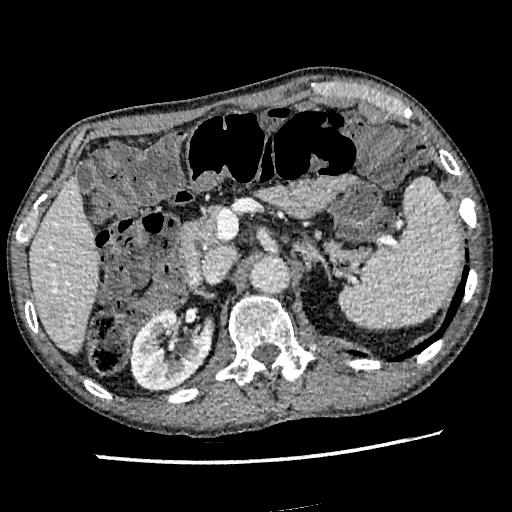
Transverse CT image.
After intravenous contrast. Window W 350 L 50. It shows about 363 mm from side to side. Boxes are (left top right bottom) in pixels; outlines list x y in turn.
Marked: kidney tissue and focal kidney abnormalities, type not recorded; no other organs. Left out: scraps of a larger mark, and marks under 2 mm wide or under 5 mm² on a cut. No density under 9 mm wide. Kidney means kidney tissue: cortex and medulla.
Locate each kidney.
Right kidney (129 309 214 393); the slice crosses its middle third. This cut lies at the very end of the left kidney.
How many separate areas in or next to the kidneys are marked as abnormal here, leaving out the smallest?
One.
Focal abnormality of the right kidney, at (155 341 165 350); only its edge is cut here.